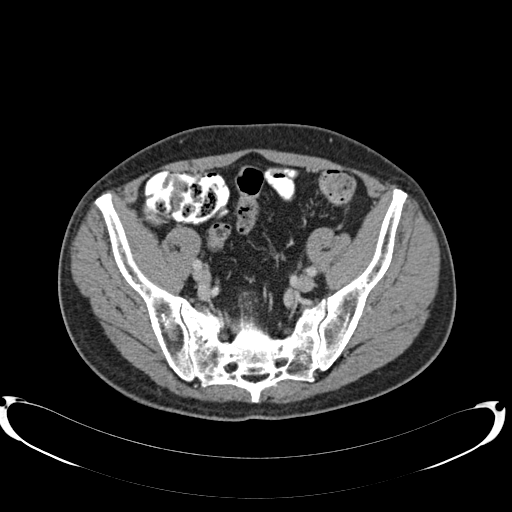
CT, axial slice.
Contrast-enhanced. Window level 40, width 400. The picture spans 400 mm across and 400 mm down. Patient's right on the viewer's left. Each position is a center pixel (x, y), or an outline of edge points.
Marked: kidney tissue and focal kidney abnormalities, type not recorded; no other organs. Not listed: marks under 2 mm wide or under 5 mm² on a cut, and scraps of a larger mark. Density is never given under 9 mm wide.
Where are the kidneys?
This slice is about 10 cm below the level of the kidneys and shows no kidney.
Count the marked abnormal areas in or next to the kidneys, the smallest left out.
None.